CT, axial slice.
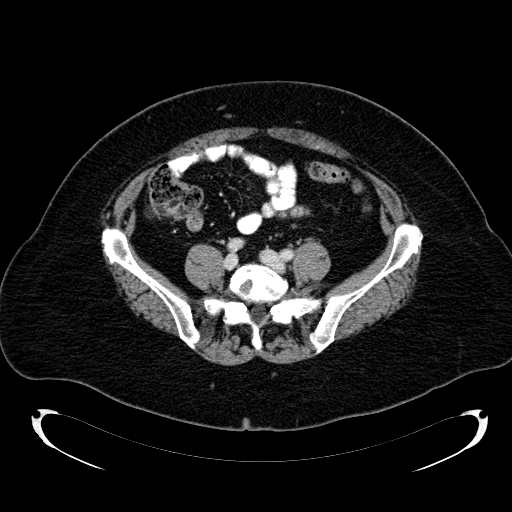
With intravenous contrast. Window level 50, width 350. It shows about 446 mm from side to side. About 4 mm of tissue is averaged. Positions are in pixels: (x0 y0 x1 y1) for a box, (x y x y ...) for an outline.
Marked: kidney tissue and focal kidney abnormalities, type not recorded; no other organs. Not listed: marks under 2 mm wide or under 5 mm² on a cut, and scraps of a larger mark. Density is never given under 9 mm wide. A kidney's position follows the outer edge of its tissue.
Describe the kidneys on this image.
The slice lies below the level of the kidneys, by roughly 5 cm; no kidney tissue is cut.